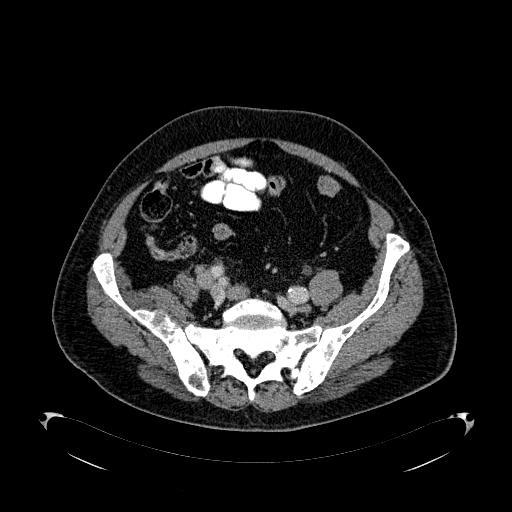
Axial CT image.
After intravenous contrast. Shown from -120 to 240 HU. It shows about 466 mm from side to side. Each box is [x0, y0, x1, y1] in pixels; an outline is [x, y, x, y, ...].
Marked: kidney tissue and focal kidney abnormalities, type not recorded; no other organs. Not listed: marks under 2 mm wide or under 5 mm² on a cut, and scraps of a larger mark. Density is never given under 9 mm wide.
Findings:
No kidney is on this slice, which lies roughly 11 cm below the level of the kidneys.